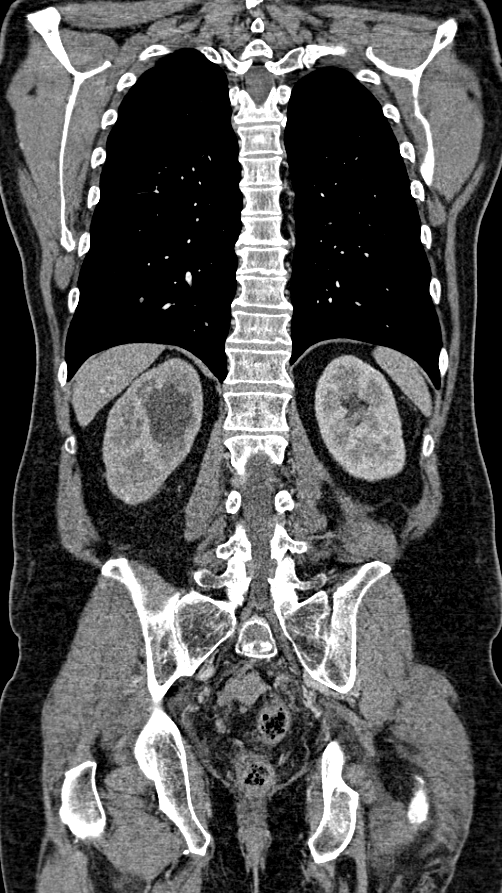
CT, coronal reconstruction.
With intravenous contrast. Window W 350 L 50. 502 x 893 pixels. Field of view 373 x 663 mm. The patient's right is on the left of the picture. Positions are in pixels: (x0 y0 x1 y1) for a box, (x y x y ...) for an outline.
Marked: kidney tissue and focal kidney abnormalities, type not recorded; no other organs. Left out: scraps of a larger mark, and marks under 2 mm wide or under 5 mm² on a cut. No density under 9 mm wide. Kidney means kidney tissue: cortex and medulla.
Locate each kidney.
Right kidney (100 356 205 505). Left kidney (313 354 408 483).
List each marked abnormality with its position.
No lesion is recorded in either kidney on this cut.